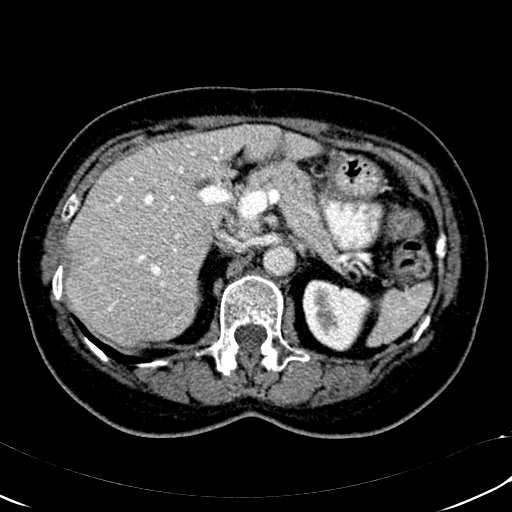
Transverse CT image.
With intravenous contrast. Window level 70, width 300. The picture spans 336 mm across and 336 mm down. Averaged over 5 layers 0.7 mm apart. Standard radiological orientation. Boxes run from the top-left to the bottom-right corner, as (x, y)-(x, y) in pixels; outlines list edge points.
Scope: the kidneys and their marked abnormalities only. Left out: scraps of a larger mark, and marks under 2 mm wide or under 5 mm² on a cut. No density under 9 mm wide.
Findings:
This cut lies at the very end of the right kidney. Left kidney tissue: outline (312, 281) (331, 283) (341, 291) (351, 290) (370, 302) (370, 308) (365, 316) (362, 330) (355, 342) (348, 348) (335, 349) (331, 346) (322, 344) (315, 338) (309, 329) (303, 309) (303, 300) (306, 288) (308, 284), at the level of its upper pole.
No focal abnormality is marked in the left kidney on this image.